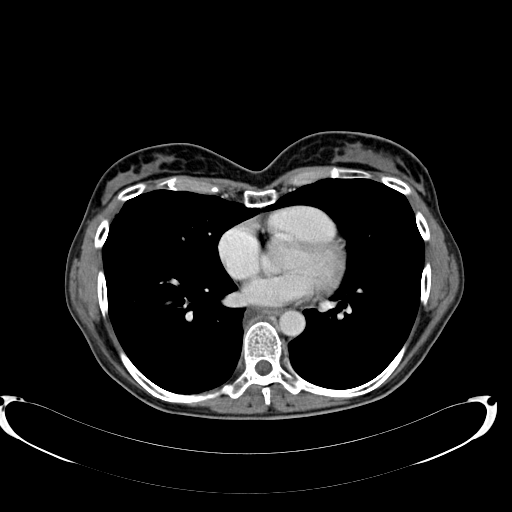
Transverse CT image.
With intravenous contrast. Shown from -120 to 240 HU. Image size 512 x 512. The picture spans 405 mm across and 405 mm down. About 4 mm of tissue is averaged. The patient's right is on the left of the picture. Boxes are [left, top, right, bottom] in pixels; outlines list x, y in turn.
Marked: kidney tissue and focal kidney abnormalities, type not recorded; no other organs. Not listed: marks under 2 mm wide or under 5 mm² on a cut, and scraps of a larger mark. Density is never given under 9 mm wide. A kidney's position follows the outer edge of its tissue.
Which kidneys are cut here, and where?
No kidney is on this slice, which lies about 11 cm above the level of the kidney.
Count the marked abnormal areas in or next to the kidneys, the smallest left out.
None.